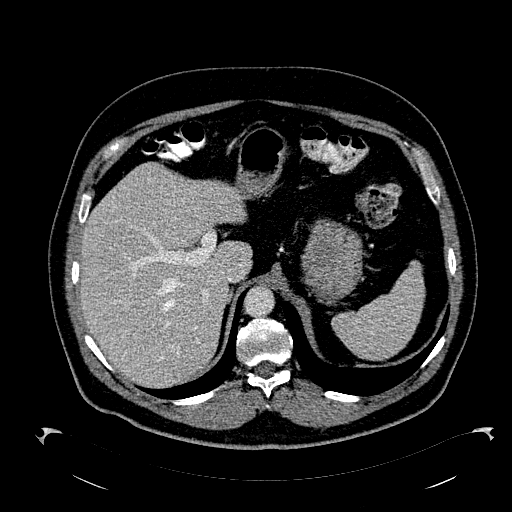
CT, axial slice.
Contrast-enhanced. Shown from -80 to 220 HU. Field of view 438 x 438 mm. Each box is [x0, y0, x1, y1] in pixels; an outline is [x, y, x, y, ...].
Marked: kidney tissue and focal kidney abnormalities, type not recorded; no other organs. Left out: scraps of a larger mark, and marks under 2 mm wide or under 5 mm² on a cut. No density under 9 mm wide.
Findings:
The slice lies above the level of the kidneys, by less than 3 cm; no kidney tissue is cut.